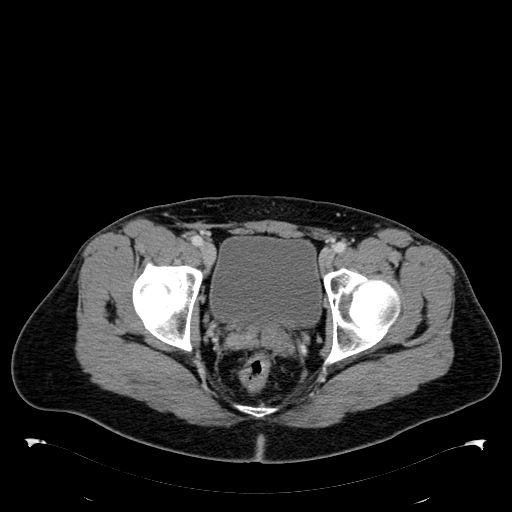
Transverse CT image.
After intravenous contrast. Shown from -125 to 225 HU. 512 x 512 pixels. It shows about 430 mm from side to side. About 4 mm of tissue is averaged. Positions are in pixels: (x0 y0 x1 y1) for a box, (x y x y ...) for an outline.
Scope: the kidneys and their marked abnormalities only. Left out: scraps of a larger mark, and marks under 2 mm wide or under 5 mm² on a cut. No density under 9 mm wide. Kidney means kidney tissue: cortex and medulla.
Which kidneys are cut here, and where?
No kidney is on this slice, which lies roughly 19 cm below the level of the kidneys.
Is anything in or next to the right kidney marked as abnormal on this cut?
No.
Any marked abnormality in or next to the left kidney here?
No.